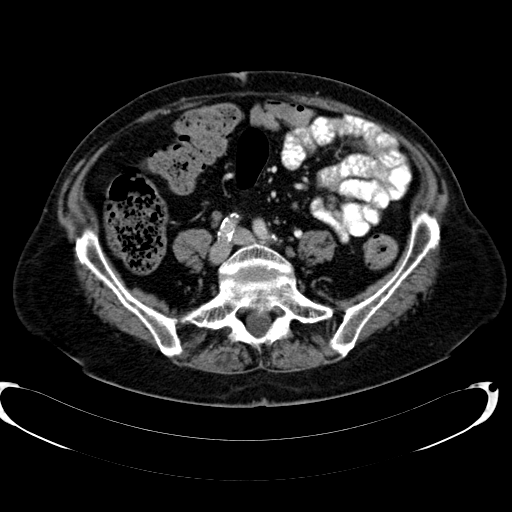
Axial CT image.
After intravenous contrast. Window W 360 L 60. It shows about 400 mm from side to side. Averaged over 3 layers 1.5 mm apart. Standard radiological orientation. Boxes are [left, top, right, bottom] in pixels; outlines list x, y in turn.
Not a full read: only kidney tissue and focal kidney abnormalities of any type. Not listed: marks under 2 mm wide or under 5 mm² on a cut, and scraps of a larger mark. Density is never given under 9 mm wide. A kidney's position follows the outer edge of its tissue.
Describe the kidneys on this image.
No kidney is on this slice, which lies less than 3 cm below the level of the kidneys.